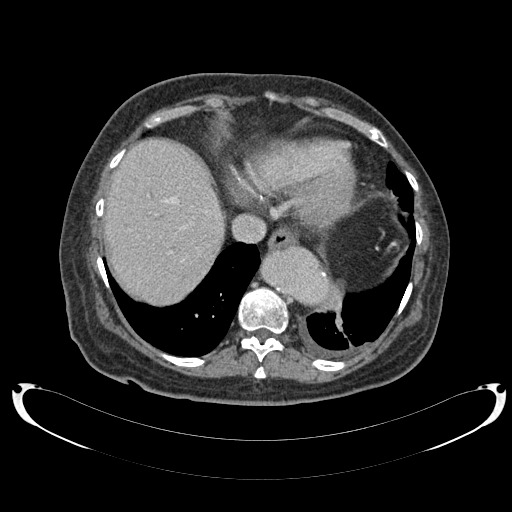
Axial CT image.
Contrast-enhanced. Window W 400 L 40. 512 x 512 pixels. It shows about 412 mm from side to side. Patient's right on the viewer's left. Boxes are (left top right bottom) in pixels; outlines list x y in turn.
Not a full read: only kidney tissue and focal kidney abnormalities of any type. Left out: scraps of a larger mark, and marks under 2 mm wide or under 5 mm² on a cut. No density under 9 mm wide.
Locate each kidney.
This slice is roughly 5 cm above the level of the kidneys and shows no kidney.
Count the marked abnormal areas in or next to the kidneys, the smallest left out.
None.